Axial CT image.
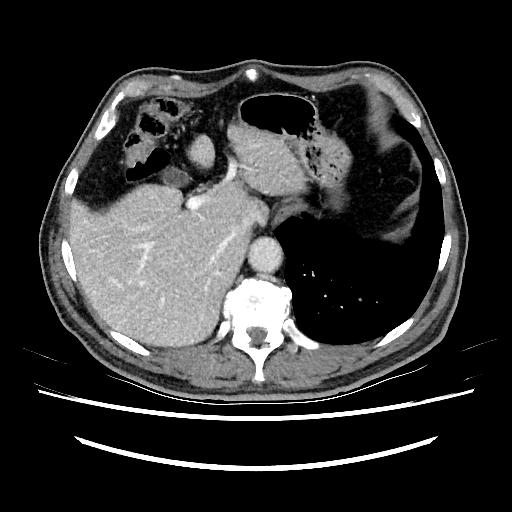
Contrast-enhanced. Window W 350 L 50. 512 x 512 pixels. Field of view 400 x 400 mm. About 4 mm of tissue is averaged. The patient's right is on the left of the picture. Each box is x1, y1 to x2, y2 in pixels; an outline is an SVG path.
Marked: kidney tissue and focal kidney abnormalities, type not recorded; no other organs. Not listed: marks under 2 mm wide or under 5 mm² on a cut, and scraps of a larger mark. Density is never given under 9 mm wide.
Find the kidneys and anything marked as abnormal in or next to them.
The slice lies above the level of the kidneys, by less than 3 cm; no kidney tissue is cut.